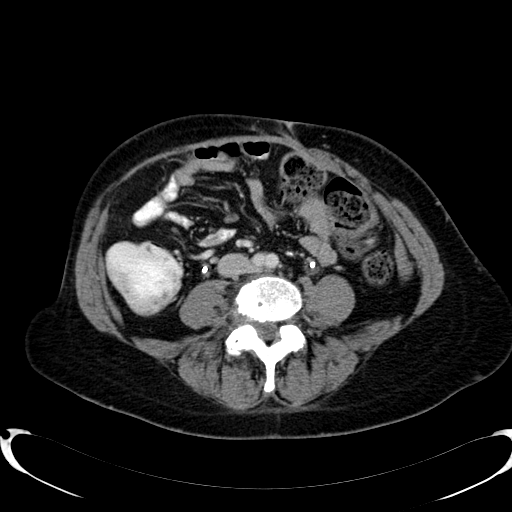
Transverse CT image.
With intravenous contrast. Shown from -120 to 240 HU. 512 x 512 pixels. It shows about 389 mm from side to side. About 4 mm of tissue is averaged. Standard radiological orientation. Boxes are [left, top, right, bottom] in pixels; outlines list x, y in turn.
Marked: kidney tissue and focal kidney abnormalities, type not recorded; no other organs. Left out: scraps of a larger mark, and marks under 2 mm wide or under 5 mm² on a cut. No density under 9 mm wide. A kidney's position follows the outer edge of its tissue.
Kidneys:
This slice is about 3 cm below the level of the kidneys and shows no kidney.